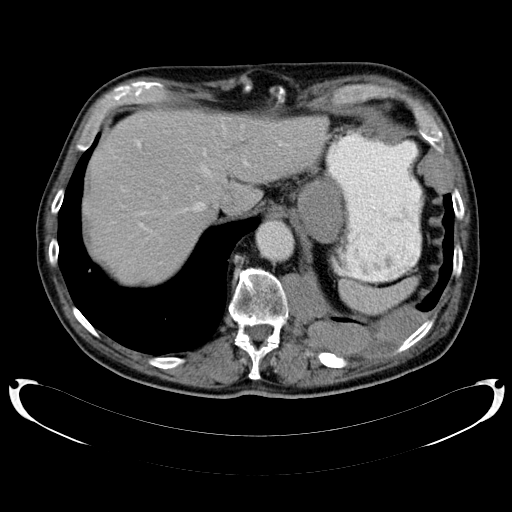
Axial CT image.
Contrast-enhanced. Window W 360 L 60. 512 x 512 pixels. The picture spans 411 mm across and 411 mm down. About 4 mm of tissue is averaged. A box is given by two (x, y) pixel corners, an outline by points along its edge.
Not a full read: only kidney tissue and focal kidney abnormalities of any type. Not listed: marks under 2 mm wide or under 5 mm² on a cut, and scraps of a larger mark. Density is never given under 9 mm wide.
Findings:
This slice is roughly 3 cm above the level of the kidneys and shows no kidney.